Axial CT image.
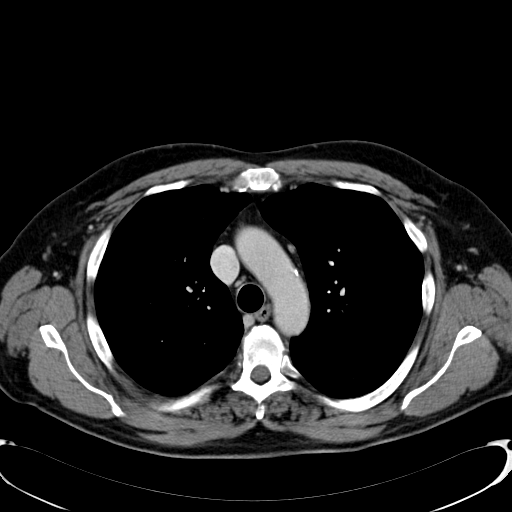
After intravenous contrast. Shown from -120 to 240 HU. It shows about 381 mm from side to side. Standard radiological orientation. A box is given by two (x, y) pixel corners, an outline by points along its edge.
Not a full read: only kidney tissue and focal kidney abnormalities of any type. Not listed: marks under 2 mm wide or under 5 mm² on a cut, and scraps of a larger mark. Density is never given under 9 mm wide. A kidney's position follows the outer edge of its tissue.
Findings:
No kidney is on this slice, which lies about 21 cm above the level of the kidneys.